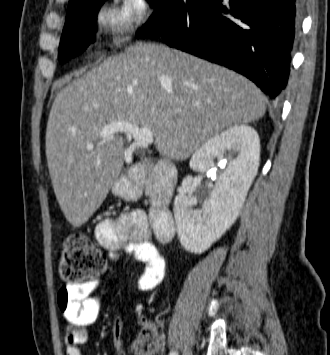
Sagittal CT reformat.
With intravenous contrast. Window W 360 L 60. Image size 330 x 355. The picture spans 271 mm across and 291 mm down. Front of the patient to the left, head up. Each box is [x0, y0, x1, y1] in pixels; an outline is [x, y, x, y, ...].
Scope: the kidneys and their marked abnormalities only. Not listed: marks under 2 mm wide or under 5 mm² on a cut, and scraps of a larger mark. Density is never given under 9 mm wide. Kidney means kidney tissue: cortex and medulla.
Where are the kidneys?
Right kidney tissue: [173, 124, 262, 254].
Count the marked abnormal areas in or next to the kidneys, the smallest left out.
None.
No lesion is recorded in the right kidney on this cut.